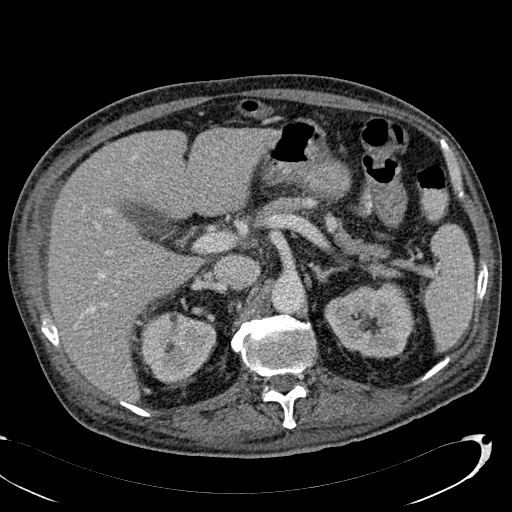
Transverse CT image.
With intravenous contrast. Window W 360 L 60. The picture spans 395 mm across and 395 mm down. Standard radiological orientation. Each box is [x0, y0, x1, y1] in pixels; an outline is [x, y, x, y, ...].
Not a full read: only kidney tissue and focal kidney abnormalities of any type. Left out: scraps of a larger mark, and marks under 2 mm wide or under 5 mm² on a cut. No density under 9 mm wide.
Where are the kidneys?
Right kidney [139, 310, 217, 386]. Left kidney [323, 282, 415, 360], cut through its upper third.
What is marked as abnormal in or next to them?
8 x 8 mm lesion of the right kidney, anterior part, at [167, 312, 179, 324].
No lesion is recorded in the left kidney on this cut.